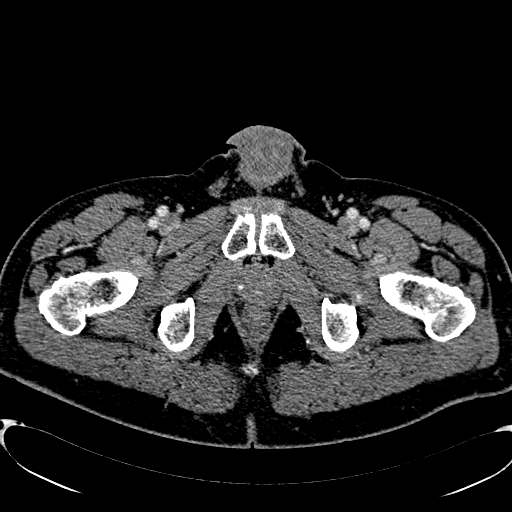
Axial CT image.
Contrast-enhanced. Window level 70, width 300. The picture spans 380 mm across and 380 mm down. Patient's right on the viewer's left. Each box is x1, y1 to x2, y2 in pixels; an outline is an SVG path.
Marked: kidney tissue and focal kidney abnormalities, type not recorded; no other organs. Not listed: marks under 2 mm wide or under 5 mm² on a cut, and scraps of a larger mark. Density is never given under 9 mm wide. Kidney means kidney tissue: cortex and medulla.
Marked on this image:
No kidney is on this slice, which lies roughly 21 cm below the level of the kidney.